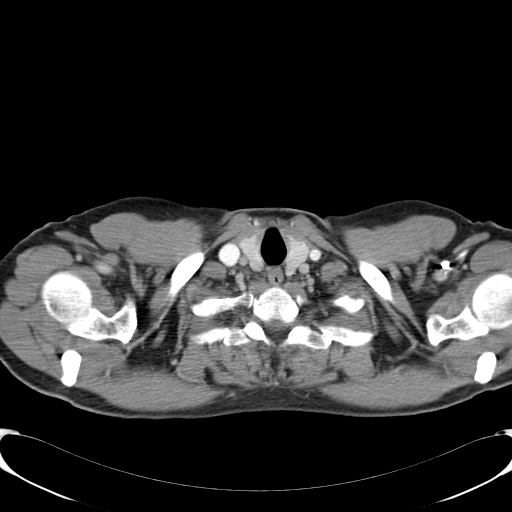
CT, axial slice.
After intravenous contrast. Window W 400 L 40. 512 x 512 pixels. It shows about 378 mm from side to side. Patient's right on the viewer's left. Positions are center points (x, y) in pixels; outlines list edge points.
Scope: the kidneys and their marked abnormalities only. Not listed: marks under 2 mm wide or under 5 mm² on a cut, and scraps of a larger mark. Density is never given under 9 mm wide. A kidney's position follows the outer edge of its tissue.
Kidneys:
The slice lies above the level of the kidney, by roughly 29 cm; no kidney tissue is cut.